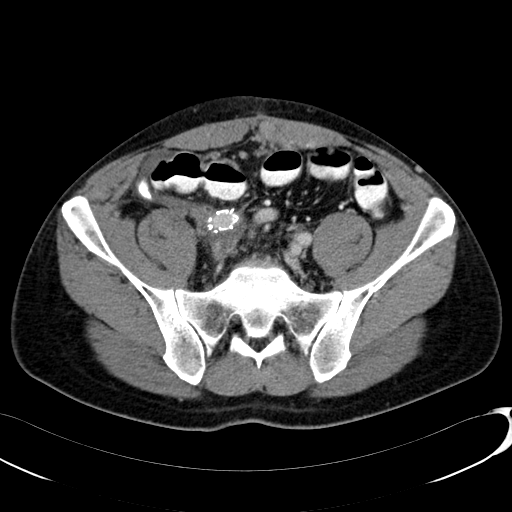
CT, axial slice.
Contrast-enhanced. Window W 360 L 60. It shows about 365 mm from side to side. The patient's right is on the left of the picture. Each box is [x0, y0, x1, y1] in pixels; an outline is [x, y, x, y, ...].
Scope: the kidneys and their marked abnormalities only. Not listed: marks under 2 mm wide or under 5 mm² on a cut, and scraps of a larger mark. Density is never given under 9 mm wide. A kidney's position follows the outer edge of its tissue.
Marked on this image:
The slice lies below the level of the kidneys, by roughly 9 cm; no kidney tissue is cut.